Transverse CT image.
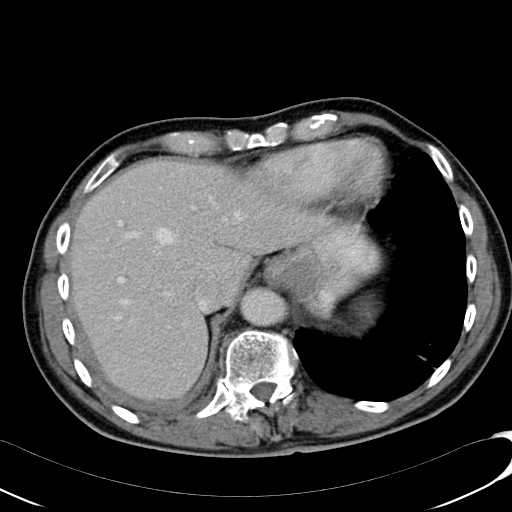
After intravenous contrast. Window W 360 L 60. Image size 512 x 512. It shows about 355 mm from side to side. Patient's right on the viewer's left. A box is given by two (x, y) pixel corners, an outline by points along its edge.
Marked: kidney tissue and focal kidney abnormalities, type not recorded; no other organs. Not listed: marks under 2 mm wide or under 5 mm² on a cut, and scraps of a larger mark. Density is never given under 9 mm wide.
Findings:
The slice lies above the level of the kidneys, by about 3 cm; no kidney tissue is cut.